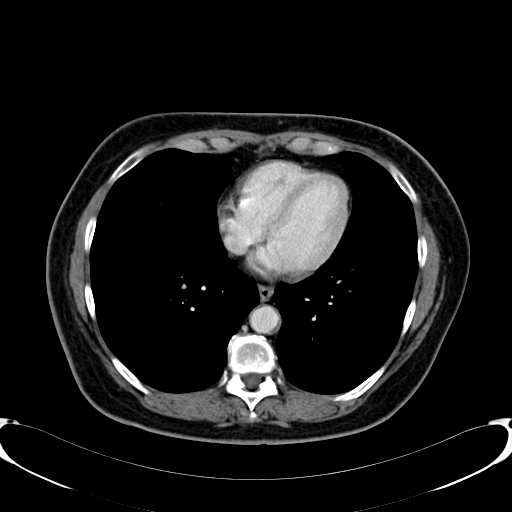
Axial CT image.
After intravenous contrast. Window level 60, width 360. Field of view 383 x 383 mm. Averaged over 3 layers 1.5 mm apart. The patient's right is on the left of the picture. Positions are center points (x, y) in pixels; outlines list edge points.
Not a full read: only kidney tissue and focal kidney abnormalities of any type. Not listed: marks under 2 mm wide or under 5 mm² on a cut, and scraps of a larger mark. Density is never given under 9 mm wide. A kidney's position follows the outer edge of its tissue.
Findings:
No kidney is on this slice, which lies about 9 cm above the level of the kidneys.